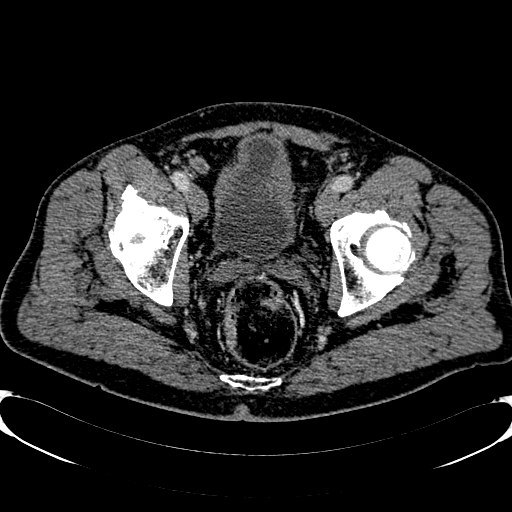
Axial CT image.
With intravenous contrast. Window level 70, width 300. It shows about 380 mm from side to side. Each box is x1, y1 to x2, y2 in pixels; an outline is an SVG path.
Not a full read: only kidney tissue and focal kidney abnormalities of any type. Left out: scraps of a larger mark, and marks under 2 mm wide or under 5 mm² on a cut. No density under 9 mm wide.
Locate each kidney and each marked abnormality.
The slice lies below the level of the kidneys, by roughly 14 cm; no kidney tissue is cut.